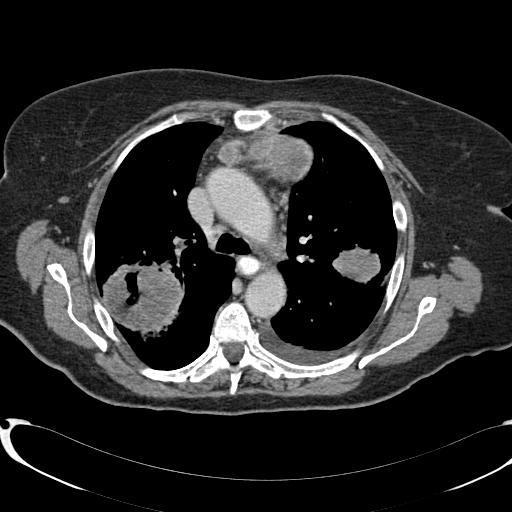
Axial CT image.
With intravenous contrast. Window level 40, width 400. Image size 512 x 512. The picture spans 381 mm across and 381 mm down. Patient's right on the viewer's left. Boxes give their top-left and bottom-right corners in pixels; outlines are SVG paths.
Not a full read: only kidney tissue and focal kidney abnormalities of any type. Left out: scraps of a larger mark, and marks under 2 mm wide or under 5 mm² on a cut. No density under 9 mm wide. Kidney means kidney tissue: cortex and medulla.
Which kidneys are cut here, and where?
This slice is roughly 16 cm above the level of the kidneys and shows no kidney.
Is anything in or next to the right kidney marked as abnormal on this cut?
No.
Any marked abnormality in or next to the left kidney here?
No.